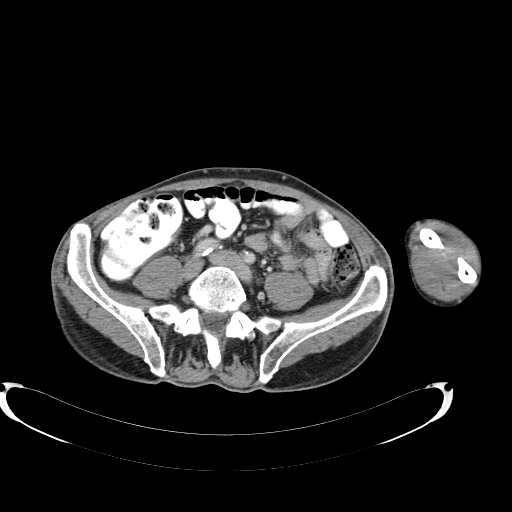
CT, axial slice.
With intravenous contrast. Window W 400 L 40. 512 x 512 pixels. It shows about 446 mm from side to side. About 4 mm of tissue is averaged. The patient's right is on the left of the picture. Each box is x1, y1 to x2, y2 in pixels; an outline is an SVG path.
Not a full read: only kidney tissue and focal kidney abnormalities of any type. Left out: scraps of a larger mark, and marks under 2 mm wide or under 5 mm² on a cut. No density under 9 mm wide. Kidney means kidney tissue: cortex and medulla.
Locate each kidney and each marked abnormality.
This slice is roughly 5 cm below the level of the kidneys and shows no kidney.